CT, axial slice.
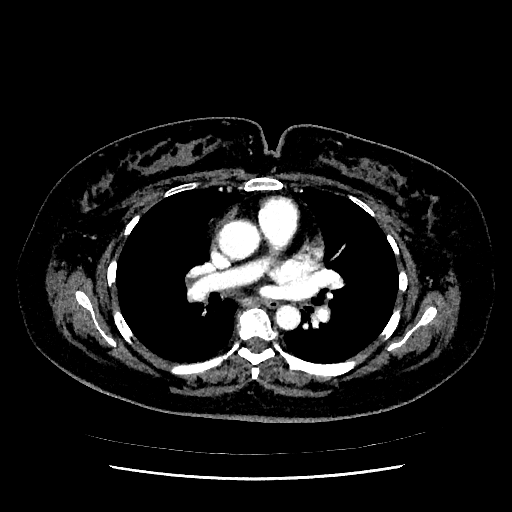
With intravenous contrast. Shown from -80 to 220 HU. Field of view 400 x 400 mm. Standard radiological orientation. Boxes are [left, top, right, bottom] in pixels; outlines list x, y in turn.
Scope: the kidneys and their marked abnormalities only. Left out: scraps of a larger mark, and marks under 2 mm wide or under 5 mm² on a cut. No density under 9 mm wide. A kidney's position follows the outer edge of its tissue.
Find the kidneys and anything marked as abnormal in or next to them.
No kidney is on this slice, which lies roughly 12 cm above the level of the kidneys.